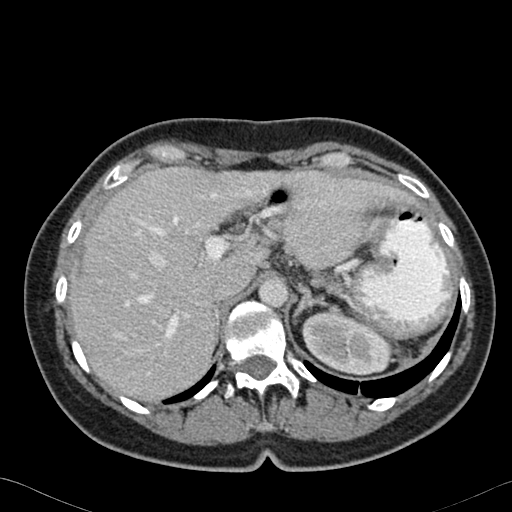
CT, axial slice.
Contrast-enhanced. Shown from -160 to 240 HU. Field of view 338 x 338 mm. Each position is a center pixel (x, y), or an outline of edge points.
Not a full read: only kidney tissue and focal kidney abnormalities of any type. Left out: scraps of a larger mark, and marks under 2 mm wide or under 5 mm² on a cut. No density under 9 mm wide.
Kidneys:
The right kidney is not seen on this cut. Left kidney tissue: outline (315, 313) (339, 314) (344, 317) (353, 319) (363, 326) (379, 334) (392, 347) (392, 357) (389, 365) (384, 371) (373, 372) (367, 375) (357, 375) (337, 370) (322, 363) (309, 350) (306, 345) (305, 338) (303, 336) (304, 322); the slice crosses its upper third.
No focal abnormality is marked in the left kidney on this image.